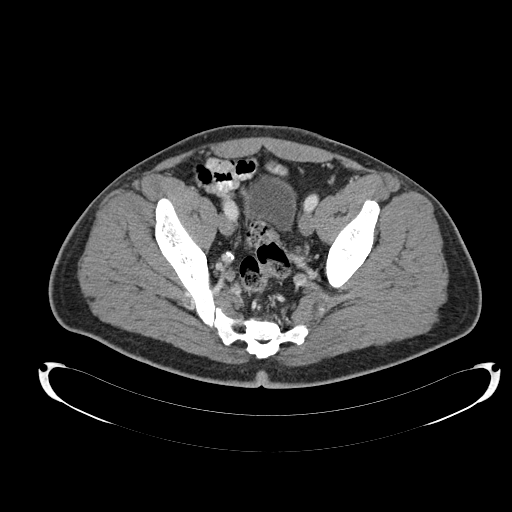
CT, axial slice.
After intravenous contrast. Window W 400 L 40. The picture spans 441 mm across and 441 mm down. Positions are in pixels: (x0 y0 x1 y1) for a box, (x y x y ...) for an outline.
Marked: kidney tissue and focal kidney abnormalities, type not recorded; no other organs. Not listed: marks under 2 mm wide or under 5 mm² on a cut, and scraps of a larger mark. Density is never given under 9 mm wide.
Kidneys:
The slice lies below the level of the kidneys, by about 12 cm; no kidney tissue is cut.